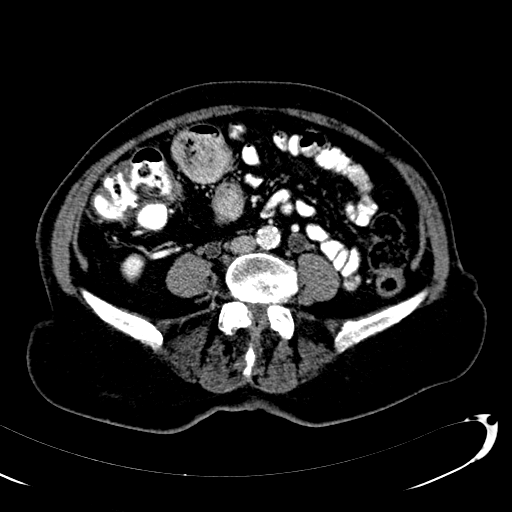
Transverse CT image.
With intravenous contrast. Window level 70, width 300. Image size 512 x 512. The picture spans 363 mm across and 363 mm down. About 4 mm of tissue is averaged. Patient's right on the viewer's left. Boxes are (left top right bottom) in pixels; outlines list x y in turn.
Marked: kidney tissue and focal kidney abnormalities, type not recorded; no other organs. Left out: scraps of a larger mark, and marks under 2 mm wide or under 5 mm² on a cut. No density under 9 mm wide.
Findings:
Right kidney tissue: outline (133 254 141 255 144 258 145 264 144 269 142 270 142 274 140 276 140 278 136 279 135 281 128 281 127 277 124 275 123 272 123 264 124 261 130 255), at the level of its lower pole. The left kidney is not seen on this cut.
No focal abnormality is marked in the right kidney on this image.